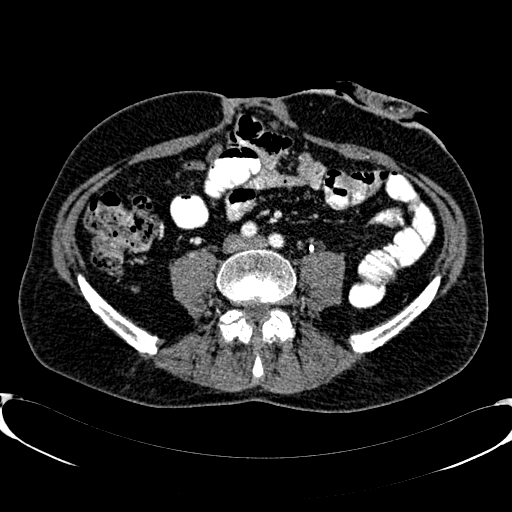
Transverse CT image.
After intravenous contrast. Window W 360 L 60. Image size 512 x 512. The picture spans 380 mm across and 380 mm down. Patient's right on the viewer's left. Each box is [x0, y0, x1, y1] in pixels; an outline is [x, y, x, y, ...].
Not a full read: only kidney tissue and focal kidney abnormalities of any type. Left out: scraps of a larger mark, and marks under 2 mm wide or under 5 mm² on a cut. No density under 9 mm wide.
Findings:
The slice lies below the level of the kidneys, by roughly 4 cm; no kidney tissue is cut.